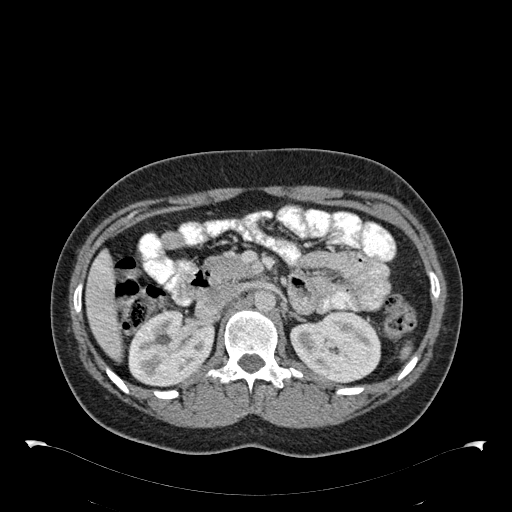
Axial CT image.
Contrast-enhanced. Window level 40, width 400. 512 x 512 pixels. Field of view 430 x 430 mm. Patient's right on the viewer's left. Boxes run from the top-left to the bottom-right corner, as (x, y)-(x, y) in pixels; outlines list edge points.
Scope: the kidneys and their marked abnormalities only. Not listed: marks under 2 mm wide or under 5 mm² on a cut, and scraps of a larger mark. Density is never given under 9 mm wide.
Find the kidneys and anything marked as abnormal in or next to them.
Right kidney (128, 309)-(216, 389), cut through its mid portion. Left kidney tissue: (289, 311)-(382, 385).
No focal abnormality is recorded in either kidney on this cut.